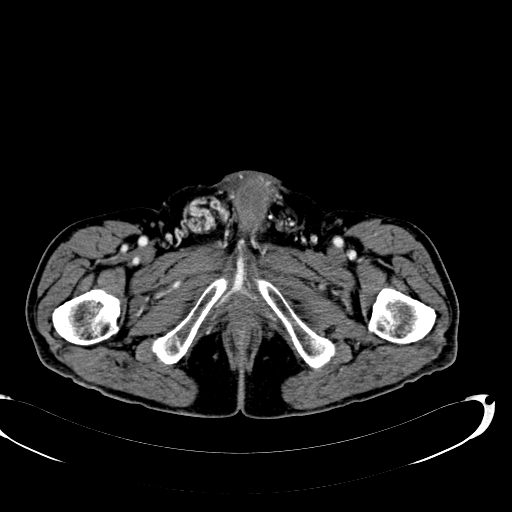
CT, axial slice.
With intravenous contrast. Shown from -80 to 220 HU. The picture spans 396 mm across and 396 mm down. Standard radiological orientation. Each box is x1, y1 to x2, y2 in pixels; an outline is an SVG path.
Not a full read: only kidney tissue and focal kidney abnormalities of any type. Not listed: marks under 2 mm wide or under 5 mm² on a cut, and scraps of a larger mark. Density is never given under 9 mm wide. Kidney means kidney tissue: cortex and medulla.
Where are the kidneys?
No kidney is on this slice, which lies roughly 21 cm below the level of the kidney.
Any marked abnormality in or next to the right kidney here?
No.
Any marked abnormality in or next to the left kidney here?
No.